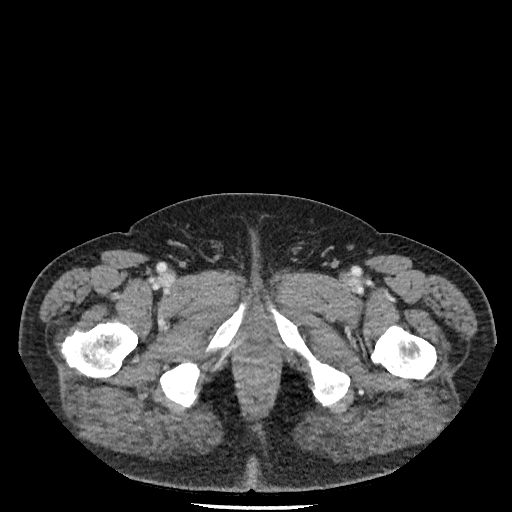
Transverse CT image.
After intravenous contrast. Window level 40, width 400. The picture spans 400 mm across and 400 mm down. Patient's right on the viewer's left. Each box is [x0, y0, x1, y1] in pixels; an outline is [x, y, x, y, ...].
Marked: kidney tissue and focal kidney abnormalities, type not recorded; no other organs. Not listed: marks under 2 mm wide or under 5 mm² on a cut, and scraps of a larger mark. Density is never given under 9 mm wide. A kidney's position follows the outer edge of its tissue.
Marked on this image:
This slice is about 20 cm below the level of the kidney and shows no kidney.